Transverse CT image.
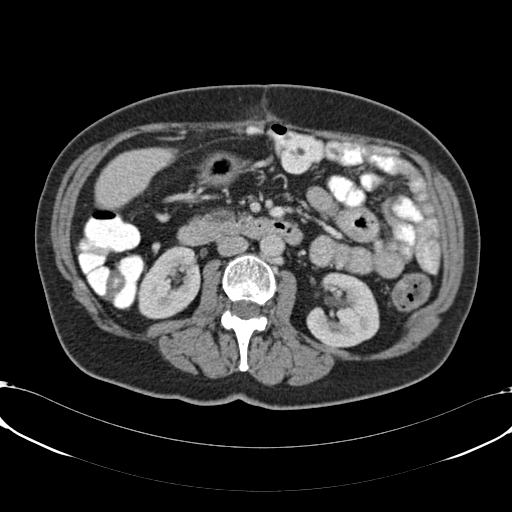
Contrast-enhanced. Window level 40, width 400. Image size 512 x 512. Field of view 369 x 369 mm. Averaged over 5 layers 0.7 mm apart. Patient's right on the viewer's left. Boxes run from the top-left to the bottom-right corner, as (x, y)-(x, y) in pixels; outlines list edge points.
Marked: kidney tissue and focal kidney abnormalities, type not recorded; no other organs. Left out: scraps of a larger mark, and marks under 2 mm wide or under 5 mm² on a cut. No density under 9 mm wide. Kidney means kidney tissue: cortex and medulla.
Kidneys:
Right kidney tissue: outline (175, 247) (185, 247) (191, 249) (194, 252) (195, 262) (197, 265) (198, 264) (201, 276) (199, 290) (192, 302) (187, 307) (176, 314) (163, 319) (149, 318) (142, 314) (138, 305) (139, 289) (141, 282) (159, 257) (164, 252). Left kidney tissue: outline (332, 273) (351, 275) (363, 281) (372, 291) (380, 314) (380, 327) (376, 334) (371, 339) (350, 348) (335, 348) (323, 343) (311, 334) (306, 324) (306, 319) (309, 312) (316, 307) (320, 307) (325, 312) (325, 317) (331, 322) (339, 322) (340, 321) (338, 318) (338, 310) (341, 308) (349, 308) (352, 305) (347, 298) (346, 293) (342, 290) (338, 290) (340, 288) (339, 287) (323, 286) (324, 277).
The left kidney shows no marked lesion here.